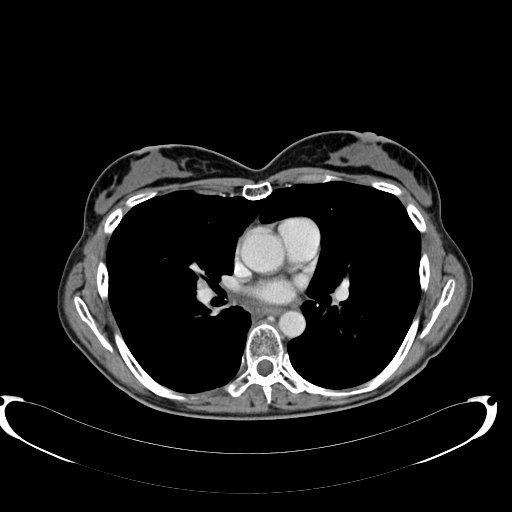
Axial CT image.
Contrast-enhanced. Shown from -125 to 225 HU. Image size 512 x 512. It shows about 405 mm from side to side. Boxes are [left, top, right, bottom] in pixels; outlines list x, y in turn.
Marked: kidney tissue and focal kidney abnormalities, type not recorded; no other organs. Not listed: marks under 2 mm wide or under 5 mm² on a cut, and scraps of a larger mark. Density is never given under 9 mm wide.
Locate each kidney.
The slice lies above the level of the kidney, by about 14 cm; no kidney tissue is cut.
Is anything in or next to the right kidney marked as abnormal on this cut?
No.
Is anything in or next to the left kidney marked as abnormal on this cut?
No.